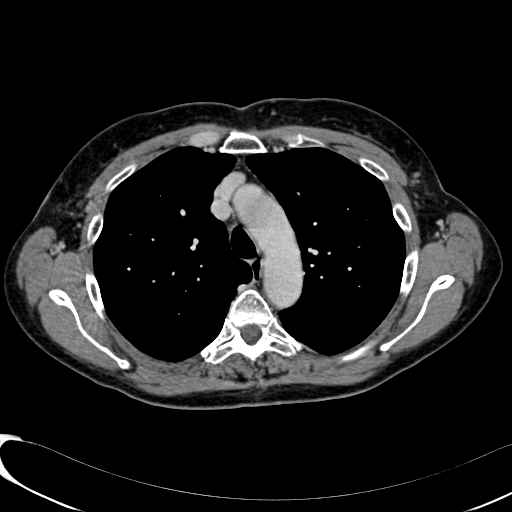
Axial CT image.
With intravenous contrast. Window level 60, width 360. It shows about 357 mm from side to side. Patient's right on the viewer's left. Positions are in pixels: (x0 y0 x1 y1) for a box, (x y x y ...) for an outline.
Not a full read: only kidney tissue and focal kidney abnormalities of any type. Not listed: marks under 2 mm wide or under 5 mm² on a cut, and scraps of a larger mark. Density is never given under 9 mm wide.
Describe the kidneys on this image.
No kidney is on this slice, which lies about 19 cm above the level of the kidneys.